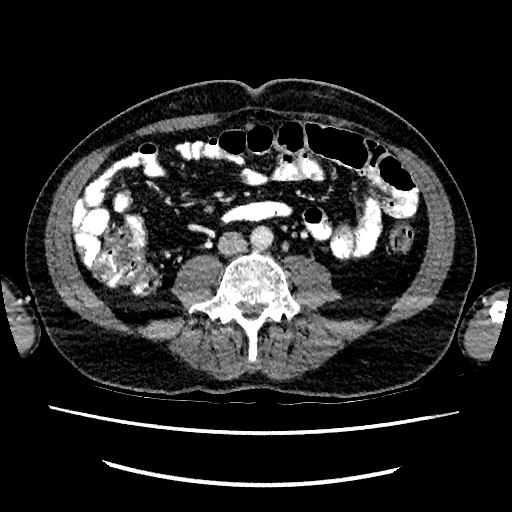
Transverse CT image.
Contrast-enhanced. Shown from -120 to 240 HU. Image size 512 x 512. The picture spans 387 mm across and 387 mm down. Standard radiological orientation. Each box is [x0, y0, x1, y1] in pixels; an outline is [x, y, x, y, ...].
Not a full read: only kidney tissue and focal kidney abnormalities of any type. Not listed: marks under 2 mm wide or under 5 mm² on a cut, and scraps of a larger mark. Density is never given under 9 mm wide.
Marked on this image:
No kidney is on this slice, which lies less than 3 cm below the level of the kidney.